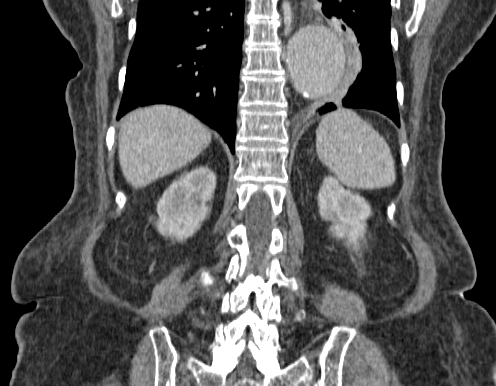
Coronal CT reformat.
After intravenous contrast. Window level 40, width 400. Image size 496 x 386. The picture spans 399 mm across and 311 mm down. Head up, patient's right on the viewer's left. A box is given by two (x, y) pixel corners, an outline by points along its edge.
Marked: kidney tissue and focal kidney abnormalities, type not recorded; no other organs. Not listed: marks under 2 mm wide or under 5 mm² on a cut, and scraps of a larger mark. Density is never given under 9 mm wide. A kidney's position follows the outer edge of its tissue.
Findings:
Right kidney tissue: outline (196, 166) (208, 166) (215, 175) (214, 192) (211, 195) (211, 198) (205, 203) (209, 207) (209, 213) (204, 222) (199, 227) (199, 229) (191, 237) (188, 237) (186, 239) (175, 239) (170, 235) (165, 235) (162, 233) (160, 229) (160, 217) (157, 215) (158, 201) (163, 195) (163, 192) (169, 187) (171, 183) (180, 176) (184, 177) (190, 170) (192, 170). Left kidney tissue: (316, 173)-(374, 251).
[{"finding": "focal lesion", "kidney": "right", "site": "lateral part", "size": "12 by 10 mm", "density": "mean about 0 HU, close to water in density", "location": "(146, 213)-(162, 226)"},
{"finding": "focal lesion", "kidney": "right", "site": "upper pole", "size": "7 by 4 mm", "location": "(179, 171)-(190, 178)"},
{"finding": "focal lesion", "kidney": "right", "notes": "smaller than 5 mm in this plane", "location": "(194, 200)-(202, 206)"},
{"finding": "focal lesion", "kidney": "right", "site": "medial part", "size": "13 by 8 mm", "location": "(203, 192)-(216, 210)"}]